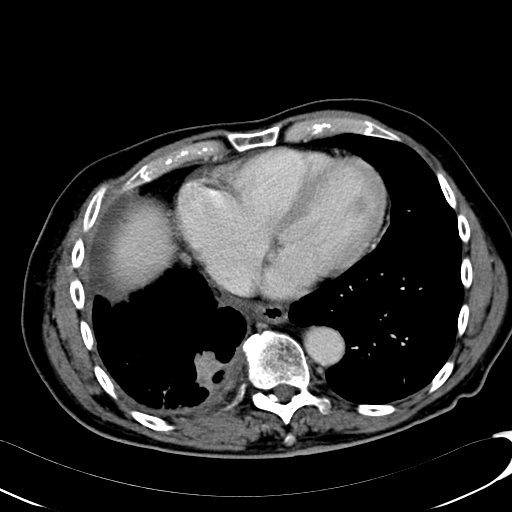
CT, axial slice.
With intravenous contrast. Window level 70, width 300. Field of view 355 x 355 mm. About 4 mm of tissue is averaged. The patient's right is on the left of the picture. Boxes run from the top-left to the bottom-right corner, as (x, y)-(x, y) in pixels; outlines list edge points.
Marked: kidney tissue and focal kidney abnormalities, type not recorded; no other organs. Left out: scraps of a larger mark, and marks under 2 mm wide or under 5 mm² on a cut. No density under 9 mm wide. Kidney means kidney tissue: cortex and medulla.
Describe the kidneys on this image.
The slice lies above the level of the kidneys, by roughly 7 cm; no kidney tissue is cut.